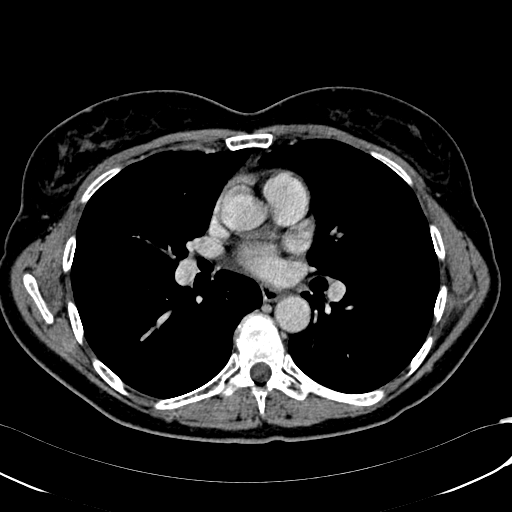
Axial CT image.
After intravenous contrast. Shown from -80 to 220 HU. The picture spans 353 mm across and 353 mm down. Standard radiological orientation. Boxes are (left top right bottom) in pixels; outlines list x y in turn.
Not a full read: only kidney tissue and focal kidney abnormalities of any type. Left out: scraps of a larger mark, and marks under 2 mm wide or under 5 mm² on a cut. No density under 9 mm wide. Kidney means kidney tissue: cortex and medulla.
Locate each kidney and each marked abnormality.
The slice lies above the level of the kidneys, by roughly 13 cm; no kidney tissue is cut.